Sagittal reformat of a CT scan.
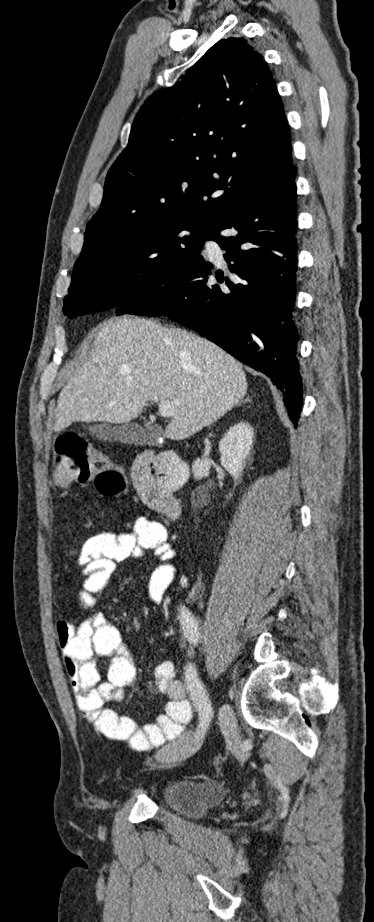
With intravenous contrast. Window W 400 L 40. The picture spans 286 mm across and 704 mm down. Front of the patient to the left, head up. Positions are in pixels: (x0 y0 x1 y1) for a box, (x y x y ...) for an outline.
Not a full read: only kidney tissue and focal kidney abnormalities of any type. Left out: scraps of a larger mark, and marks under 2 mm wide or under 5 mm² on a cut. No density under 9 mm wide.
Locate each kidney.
The right renal parenchyma is at (218 421 254 478).
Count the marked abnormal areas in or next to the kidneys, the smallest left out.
None.
No focal abnormality is marked in the right kidney on this image.